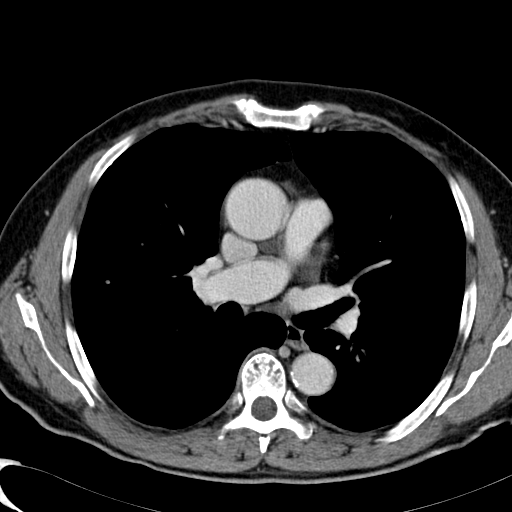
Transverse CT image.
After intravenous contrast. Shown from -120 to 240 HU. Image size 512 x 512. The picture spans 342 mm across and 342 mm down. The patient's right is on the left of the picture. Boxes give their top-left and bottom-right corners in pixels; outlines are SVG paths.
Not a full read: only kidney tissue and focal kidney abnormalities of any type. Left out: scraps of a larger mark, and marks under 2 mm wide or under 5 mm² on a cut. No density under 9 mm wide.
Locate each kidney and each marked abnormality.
The slice lies above the level of the kidneys, by roughly 15 cm; no kidney tissue is cut.